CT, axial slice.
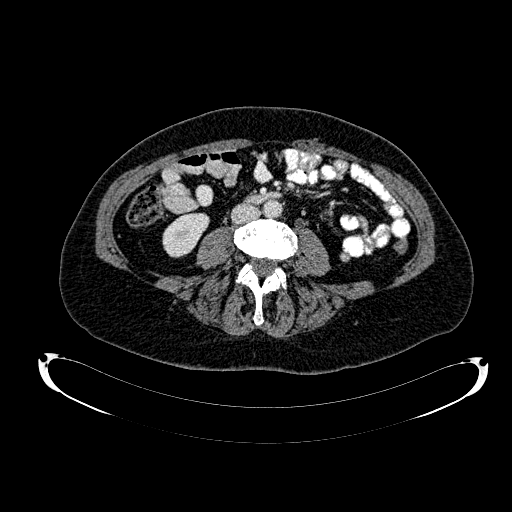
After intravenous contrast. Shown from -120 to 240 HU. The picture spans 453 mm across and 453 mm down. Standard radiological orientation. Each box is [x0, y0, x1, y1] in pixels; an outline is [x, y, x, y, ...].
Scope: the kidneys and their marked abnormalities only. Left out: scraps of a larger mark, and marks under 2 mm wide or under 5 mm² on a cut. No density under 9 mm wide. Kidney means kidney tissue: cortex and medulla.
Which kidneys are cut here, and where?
Right kidney tissue: outline [191, 214, 207, 215, 209, 217, 208, 227, 206, 231, 201, 235, 196, 246, 190, 253, 180, 258, 171, 257, 165, 250, 163, 243, 164, 233, 168, 226, 173, 223, 177, 218], at the level of its lower third. The left kidney is not seen on this cut.
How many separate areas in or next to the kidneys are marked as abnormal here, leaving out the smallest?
None.
No abnormality is recorded in the right kidney on this cut.